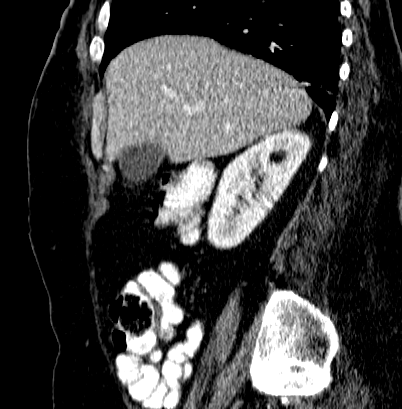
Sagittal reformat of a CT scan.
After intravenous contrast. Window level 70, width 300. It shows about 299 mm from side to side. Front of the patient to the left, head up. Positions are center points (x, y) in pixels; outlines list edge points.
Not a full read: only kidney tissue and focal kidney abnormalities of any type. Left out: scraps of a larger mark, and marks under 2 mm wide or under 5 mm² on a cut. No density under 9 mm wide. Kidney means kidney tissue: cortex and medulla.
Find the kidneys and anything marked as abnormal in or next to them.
Right kidney tissue: outline (288, 129) (293, 129) (295, 131) (302, 131) (301, 134) (308, 136) (311, 145) (303, 163) (293, 176) (293, 179) (290, 181) (284, 195) (278, 199) (278, 201) (269, 211) (265, 218) (237, 246) (228, 248) (226, 250) (220, 250) (216, 248) (208, 239) (208, 220) (210, 218) (214, 202) (218, 195) (219, 184) (226, 169) (235, 159) (242, 155) (251, 147) (265, 139) (268, 139) (271, 135) (276, 135) (281, 131) (286, 131).
The right kidney shows no marked lesion here.